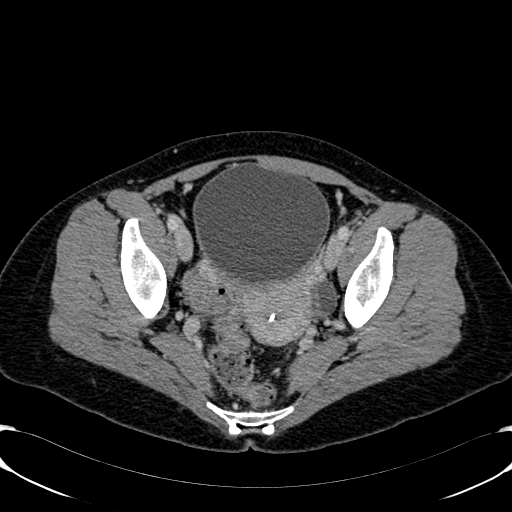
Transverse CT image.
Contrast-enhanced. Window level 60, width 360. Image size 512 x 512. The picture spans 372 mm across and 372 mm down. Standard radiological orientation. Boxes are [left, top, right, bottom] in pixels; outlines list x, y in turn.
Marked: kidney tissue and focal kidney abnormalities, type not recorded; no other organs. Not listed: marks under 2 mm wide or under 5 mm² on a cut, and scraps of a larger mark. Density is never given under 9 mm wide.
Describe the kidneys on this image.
The slice lies below the level of the kidneys, by roughly 11 cm; no kidney tissue is cut.